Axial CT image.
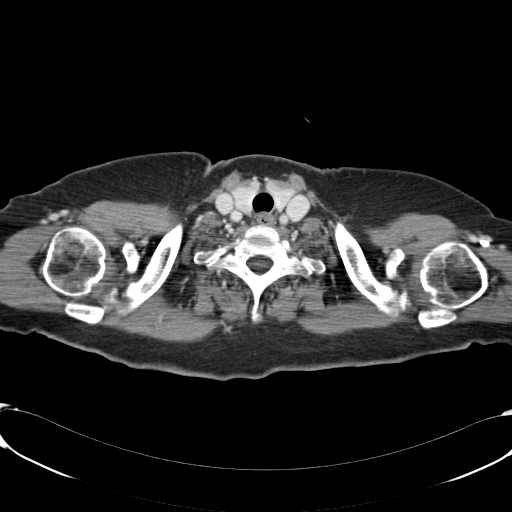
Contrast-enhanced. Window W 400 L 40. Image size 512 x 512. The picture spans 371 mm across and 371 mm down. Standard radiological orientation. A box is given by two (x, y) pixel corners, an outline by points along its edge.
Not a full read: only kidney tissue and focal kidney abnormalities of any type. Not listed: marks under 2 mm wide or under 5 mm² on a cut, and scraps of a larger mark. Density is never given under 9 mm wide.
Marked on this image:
This slice is about 25 cm above the level of the kidneys and shows no kidney.